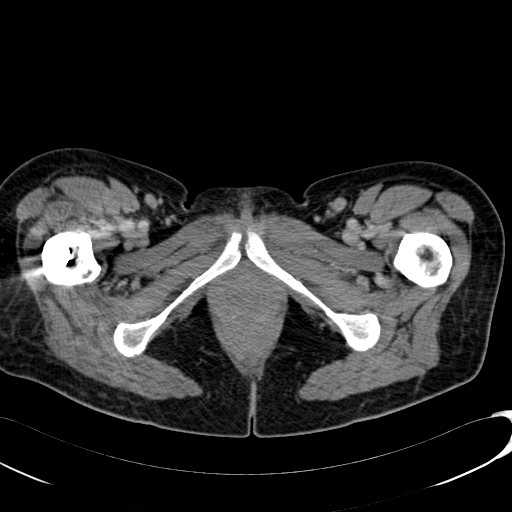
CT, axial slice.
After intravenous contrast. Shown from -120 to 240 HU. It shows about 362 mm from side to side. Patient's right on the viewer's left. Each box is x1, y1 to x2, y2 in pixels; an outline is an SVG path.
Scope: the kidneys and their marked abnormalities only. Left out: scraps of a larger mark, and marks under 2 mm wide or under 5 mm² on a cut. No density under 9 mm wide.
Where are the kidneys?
No kidney is on this slice, which lies roughly 24 cm below the level of the kidneys.
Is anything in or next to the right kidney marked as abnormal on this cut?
No.
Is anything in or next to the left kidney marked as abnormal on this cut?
No.